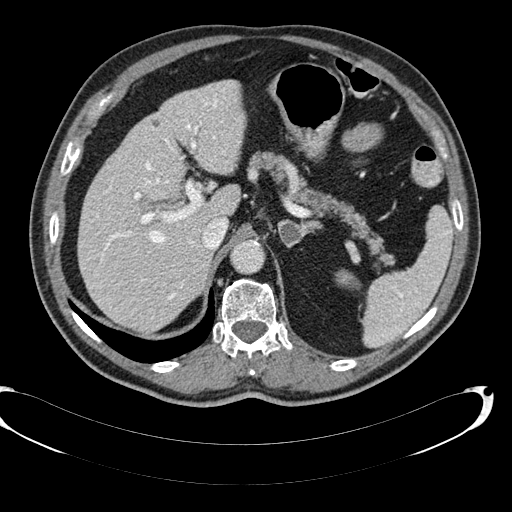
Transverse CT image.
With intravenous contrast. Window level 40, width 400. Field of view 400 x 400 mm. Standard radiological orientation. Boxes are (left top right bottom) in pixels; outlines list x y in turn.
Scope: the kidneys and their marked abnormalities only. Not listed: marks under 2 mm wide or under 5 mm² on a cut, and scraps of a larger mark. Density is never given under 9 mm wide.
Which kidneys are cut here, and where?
No kidney is on this slice, which lies less than 3 cm above the level of the kidney.
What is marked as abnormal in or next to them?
None.